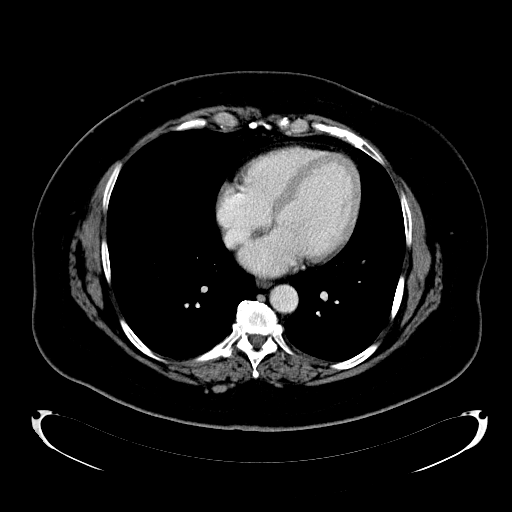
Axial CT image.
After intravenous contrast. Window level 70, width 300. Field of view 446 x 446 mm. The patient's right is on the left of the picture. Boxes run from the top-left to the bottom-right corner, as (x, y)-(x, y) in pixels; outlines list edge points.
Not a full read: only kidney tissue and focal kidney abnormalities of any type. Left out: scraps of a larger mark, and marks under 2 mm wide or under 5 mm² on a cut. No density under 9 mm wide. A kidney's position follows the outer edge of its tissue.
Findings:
The slice lies above the level of the kidneys, by about 10 cm; no kidney tissue is cut.